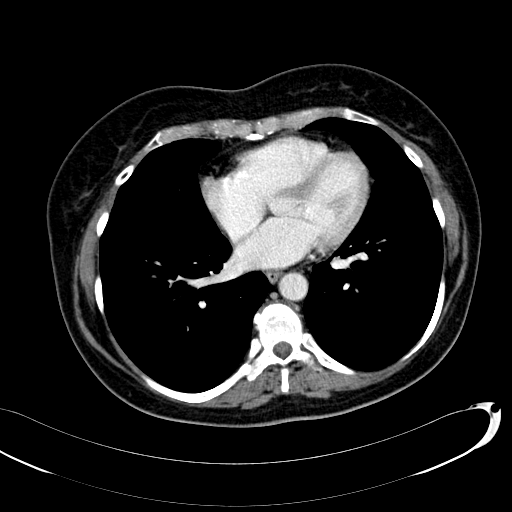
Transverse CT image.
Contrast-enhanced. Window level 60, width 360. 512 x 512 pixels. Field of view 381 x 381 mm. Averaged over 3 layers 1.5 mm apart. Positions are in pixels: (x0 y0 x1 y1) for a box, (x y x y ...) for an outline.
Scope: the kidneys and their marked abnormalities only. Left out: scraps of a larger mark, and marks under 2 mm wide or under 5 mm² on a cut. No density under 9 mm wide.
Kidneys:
The slice lies above the level of the kidneys, by about 11 cm; no kidney tissue is cut.